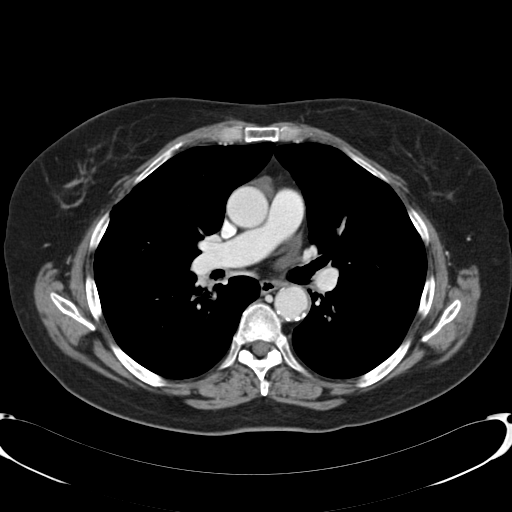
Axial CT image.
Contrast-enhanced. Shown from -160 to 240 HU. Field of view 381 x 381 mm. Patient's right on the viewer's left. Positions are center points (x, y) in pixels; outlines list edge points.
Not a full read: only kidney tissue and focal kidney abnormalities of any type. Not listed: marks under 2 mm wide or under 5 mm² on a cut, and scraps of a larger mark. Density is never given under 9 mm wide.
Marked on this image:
The slice lies above the level of the kidney, by roughly 14 cm; no kidney tissue is cut.